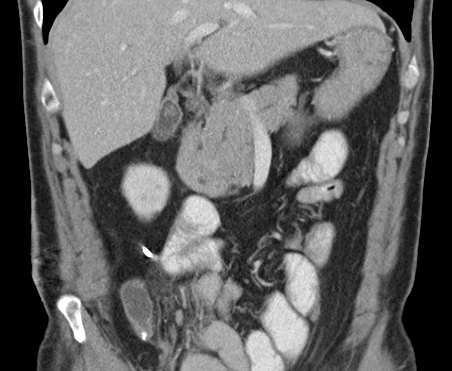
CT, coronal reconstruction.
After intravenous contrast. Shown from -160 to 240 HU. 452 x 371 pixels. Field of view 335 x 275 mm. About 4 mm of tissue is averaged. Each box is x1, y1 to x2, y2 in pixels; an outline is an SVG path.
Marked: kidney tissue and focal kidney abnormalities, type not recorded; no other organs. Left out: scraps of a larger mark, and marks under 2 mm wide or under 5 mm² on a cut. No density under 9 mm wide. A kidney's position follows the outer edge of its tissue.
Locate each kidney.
Right kidney tissue: outline M139 164L152 165L162 170L165 173L168 180L169 186L167 200L161 211L151 218H141L134 211L124 192V180L129 168Z. The left kidney is not seen on this cut.
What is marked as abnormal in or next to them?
None to list on this cut.